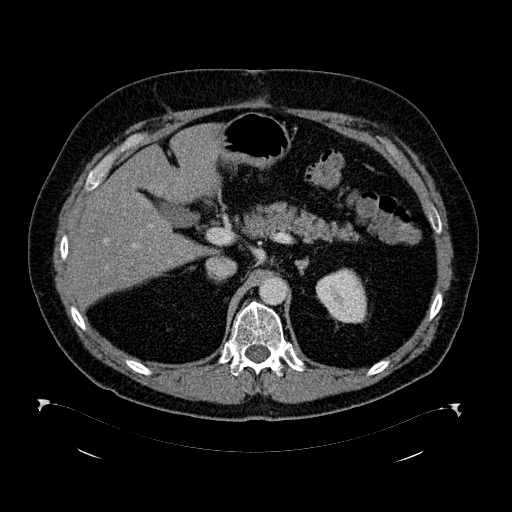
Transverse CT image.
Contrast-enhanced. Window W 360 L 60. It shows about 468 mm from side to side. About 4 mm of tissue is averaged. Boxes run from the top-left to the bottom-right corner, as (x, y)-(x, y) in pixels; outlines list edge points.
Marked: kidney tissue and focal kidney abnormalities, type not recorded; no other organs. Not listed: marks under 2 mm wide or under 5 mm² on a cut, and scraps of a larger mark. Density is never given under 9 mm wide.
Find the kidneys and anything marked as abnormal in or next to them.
The right kidney is not seen on this cut. Left kidney tissue: outline (335, 271) (352, 272) (360, 280) (365, 292) (367, 303) (367, 314) (364, 320) (360, 323) (346, 323) (334, 318) (324, 306) (317, 293) (318, 281), cut through its upper pole.
No focal abnormality is recorded in the left kidney on this cut.